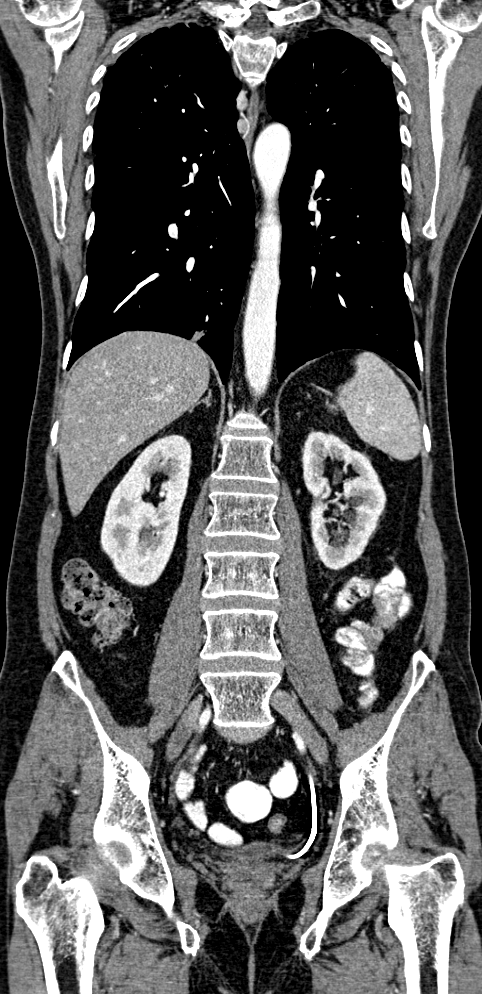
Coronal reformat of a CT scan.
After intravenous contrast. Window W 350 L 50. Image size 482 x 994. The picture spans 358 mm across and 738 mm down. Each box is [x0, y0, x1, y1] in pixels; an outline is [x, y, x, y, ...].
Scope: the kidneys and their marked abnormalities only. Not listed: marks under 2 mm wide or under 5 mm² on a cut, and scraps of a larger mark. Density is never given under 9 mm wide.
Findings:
Right kidney tissue: [99, 433, 194, 589]. Left kidney [301, 429, 388, 572].
No focal abnormality is marked in either kidney on this image.